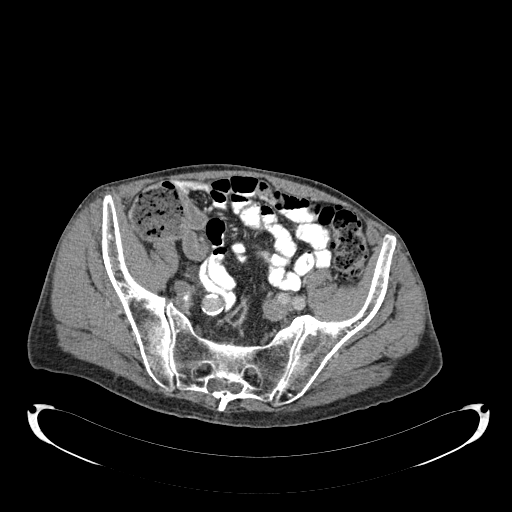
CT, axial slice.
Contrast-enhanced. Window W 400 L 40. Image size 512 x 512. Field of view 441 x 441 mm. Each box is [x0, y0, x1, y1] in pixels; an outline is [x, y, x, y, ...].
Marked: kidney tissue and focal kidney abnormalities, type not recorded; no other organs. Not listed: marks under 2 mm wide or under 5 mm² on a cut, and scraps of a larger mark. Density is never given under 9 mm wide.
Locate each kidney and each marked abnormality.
This slice is roughly 5 cm below the level of the kidneys and shows no kidney.